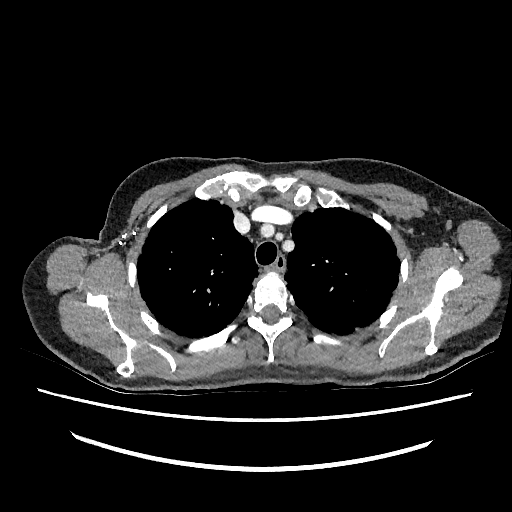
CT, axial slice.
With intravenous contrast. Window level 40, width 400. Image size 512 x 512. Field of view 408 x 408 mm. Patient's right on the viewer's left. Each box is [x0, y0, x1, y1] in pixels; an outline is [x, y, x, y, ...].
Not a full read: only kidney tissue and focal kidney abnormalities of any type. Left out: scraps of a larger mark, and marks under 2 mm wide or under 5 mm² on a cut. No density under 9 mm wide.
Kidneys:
The slice lies above the level of the kidneys, by about 21 cm; no kidney tissue is cut.